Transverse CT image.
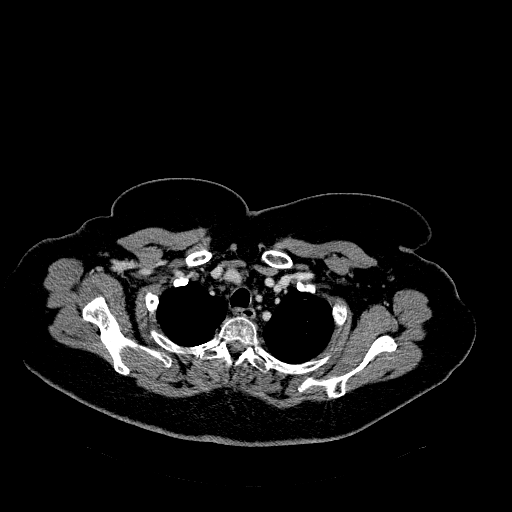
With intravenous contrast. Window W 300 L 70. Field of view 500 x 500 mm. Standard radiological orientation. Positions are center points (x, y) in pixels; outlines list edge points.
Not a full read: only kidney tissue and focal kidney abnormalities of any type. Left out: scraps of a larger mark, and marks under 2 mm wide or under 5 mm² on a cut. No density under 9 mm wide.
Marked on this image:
The slice lies above the level of the kidneys, by about 22 cm; no kidney tissue is cut.